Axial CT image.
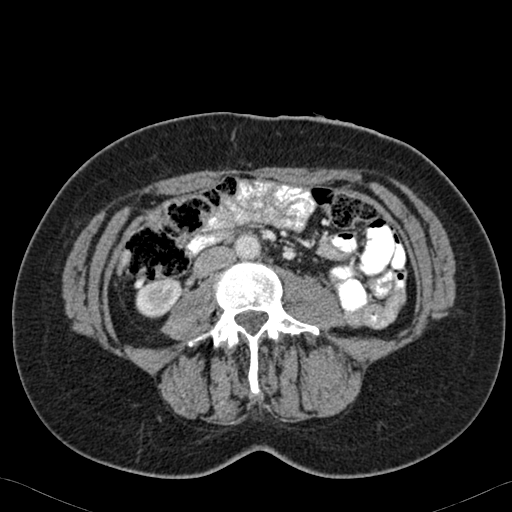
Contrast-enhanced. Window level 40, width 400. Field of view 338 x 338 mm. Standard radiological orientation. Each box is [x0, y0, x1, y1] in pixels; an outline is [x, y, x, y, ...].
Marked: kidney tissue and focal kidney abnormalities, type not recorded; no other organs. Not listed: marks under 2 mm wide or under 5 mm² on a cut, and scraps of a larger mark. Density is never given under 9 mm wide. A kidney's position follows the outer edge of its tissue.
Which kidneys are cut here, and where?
Right kidney [134, 276, 183, 319], at the level of its lower pole. No left kidney on this image.
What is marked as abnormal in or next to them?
The right kidney shows no marked focal abnormality here.